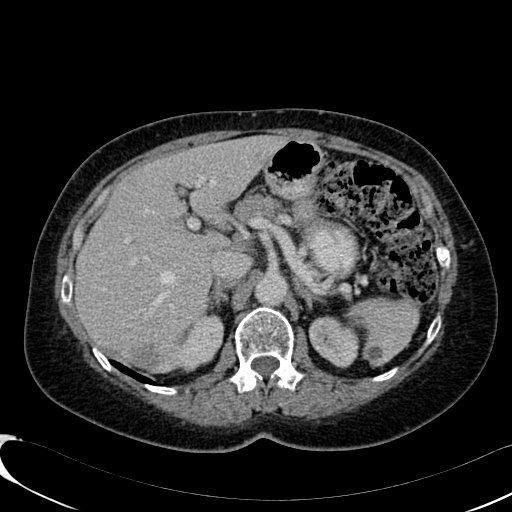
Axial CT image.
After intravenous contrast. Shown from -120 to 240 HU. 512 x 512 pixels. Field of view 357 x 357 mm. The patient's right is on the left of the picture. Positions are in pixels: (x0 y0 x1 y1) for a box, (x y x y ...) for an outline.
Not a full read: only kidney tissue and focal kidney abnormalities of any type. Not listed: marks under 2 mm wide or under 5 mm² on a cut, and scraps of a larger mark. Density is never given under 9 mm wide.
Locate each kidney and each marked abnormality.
Right kidney tissue: (176 314 224 372); the slice crosses its upper pole. Left kidney (306 315 361 369), cut through its upper pole.
No focal abnormality is marked in either kidney on this image.